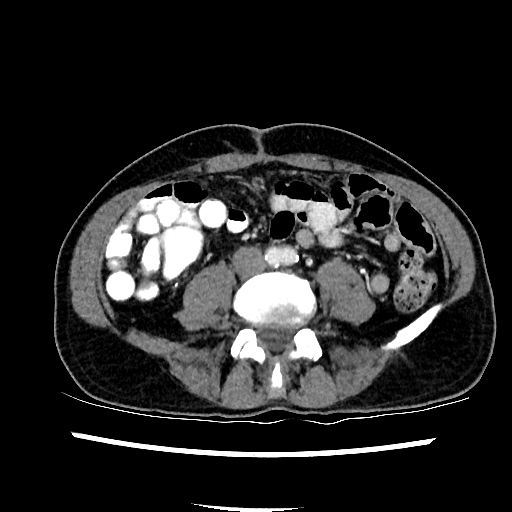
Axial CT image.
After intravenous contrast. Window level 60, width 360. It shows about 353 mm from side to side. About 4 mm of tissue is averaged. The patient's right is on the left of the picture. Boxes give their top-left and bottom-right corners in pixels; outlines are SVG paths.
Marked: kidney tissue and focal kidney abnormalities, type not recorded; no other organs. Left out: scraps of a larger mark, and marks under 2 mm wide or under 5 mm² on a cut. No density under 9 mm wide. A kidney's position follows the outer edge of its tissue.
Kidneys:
No kidney is on this slice, which lies roughly 4 cm below the level of the kidneys.